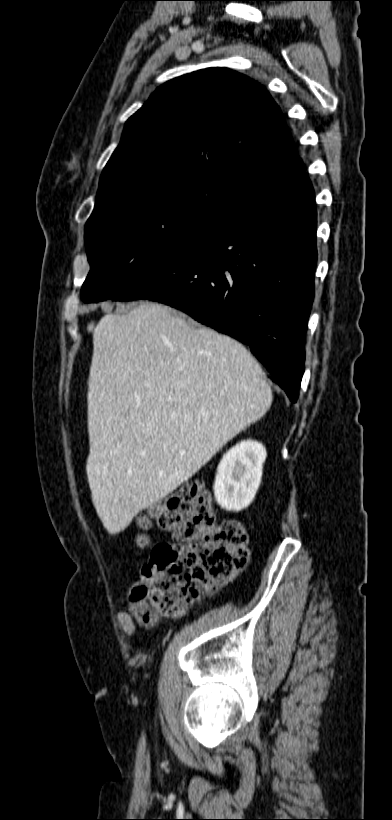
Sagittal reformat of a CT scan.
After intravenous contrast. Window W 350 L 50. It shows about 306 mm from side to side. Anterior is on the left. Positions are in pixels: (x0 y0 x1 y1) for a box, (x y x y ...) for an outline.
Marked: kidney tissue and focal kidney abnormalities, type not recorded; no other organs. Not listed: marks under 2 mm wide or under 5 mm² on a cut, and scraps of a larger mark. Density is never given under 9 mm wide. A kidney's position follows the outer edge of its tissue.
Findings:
Right kidney (212 440 267 513).
The right kidney shows no marked lesion here.